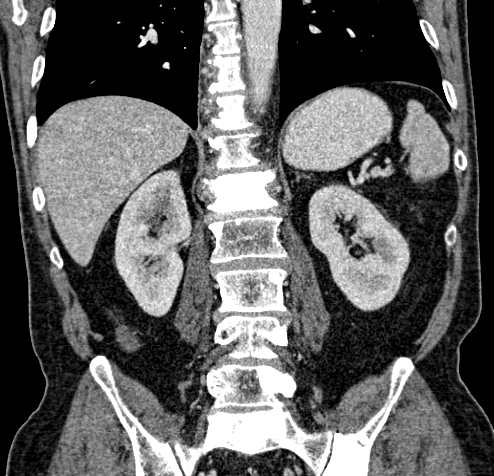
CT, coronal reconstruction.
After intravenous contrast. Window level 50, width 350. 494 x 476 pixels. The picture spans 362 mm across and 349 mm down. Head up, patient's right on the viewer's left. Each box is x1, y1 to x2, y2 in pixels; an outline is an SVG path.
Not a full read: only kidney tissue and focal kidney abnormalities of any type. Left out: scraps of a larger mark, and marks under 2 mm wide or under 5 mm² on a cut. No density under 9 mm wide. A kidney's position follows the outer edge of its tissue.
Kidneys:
Right kidney x1=113 y1=169 x2=193 y2=319. Left kidney tissue: x1=307 y1=183 x2=412 y2=313.
The left kidney shows no marked lesion here.